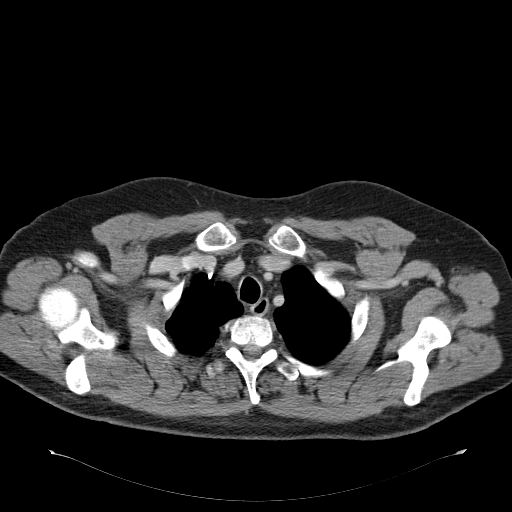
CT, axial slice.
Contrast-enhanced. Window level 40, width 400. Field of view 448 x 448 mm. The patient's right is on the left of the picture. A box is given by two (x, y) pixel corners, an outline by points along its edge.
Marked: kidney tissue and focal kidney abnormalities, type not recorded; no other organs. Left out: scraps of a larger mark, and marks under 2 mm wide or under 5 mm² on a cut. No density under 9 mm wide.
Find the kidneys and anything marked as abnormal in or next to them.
No kidney is on this slice, which lies about 26 cm above the level of the kidneys.